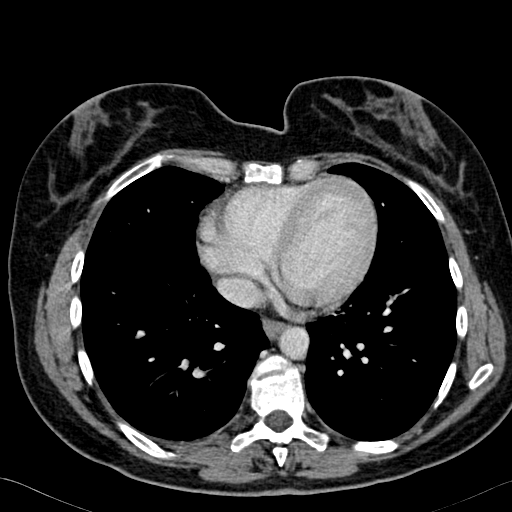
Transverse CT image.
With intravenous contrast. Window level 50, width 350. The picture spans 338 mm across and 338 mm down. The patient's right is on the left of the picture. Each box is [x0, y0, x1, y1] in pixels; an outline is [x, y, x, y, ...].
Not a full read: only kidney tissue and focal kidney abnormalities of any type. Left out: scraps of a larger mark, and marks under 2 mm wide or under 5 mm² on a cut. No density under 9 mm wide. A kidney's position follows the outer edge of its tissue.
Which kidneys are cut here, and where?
The slice lies above the level of the kidneys, by about 6 cm; no kidney tissue is cut.
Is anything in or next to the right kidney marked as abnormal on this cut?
No.
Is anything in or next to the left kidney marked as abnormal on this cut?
No.